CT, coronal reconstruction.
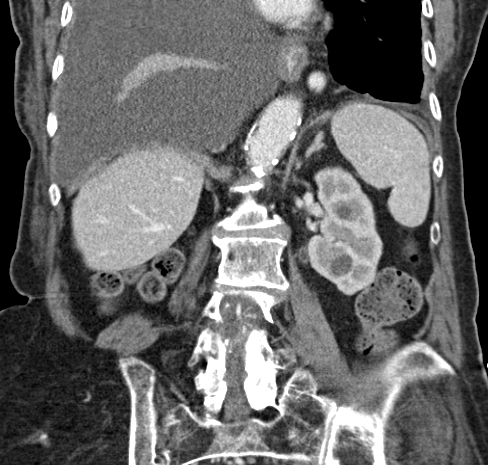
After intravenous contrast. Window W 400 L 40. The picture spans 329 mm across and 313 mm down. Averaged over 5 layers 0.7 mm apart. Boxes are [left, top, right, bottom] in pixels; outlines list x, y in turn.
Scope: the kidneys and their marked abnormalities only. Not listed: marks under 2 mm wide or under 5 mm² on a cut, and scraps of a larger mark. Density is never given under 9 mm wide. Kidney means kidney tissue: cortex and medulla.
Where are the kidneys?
The right kidney is not seen on this cut. Left kidney tissue: outline [326, 168, 340, 168, 349, 173, 357, 181, 362, 191, 371, 202, 375, 217, 375, 228, 382, 243, 381, 256, 372, 280, 360, 291, 351, 295, 342, 293, 329, 279, 320, 274, 310, 264, 308, 245, 313, 237, 321, 234, 321, 222, 326, 213, 323, 206, 319, 201, 316, 176, 320, 171].
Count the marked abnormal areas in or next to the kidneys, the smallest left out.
Two.
- Focal lesion of the left kidney, lower third, 18 mm, at [329, 253, 351, 278]; mean about 15 HU, hypodense to the adjacent parenchyma (105 HU).
- Focal lesion of the left kidney, middle third, 11 mm, at [336, 204, 353, 221]; attenuation near 10 HU, close to water in density, lower than the kidney tissue beside it (about 110 HU).